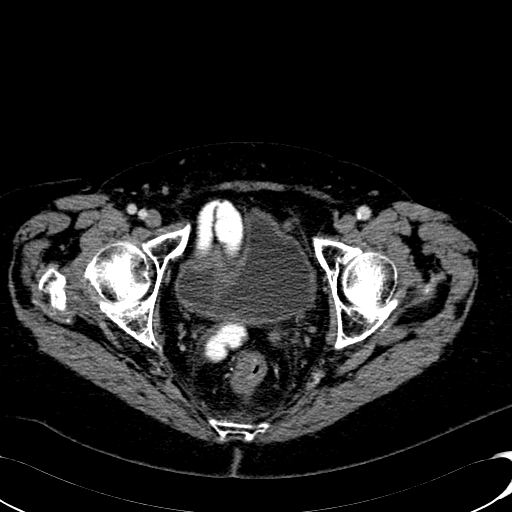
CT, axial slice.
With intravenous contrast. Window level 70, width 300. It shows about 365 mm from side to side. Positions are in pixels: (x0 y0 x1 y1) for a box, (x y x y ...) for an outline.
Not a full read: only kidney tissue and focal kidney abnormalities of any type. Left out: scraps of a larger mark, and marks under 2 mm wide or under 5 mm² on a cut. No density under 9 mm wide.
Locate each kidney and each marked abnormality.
This slice is roughly 13 cm below the level of the kidneys and shows no kidney.